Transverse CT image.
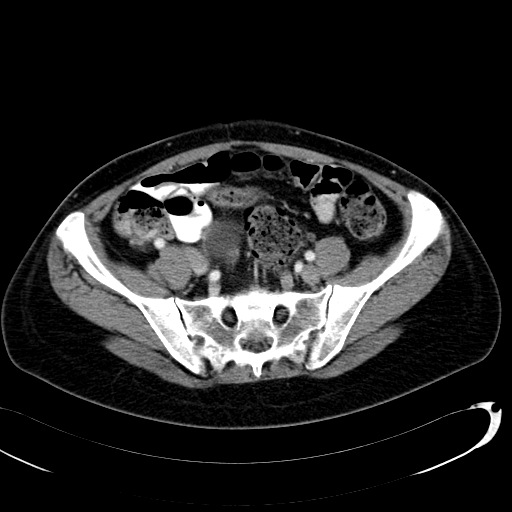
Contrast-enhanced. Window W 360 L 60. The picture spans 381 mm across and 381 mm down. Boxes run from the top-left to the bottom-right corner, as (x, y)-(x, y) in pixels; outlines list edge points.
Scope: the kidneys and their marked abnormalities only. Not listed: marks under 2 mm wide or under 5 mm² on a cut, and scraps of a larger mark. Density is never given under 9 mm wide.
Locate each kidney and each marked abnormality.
The slice lies below the level of the kidneys, by roughly 7 cm; no kidney tissue is cut.